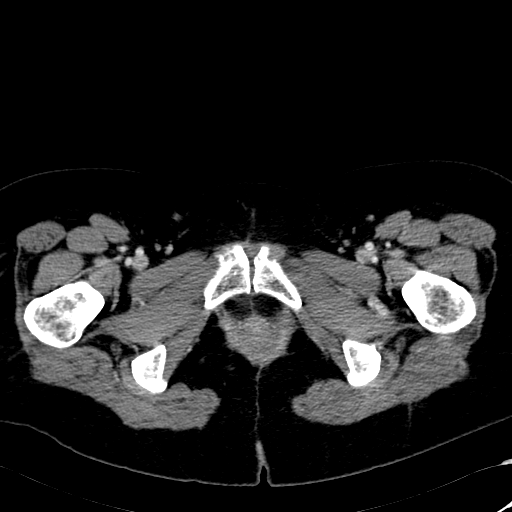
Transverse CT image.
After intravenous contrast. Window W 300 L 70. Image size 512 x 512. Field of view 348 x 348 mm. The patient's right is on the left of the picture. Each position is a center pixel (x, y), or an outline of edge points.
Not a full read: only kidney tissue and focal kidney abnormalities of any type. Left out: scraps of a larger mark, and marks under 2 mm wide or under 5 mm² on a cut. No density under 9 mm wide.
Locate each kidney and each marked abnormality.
This slice is about 18 cm below the level of the kidneys and shows no kidney.